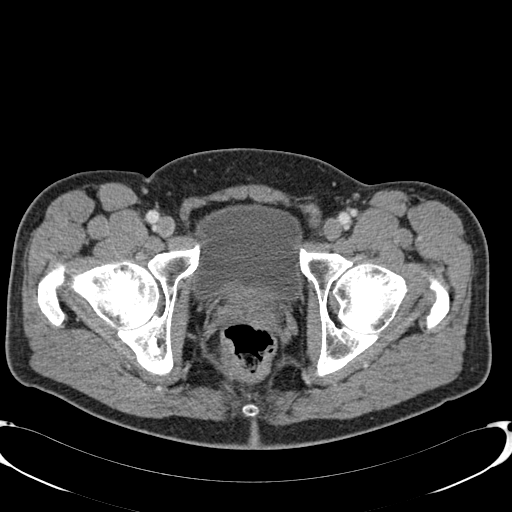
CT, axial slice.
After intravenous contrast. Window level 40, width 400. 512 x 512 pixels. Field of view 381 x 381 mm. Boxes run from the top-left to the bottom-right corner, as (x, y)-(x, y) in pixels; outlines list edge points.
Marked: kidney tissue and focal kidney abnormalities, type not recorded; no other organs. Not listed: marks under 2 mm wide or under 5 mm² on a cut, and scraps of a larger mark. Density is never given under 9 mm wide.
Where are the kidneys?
No kidney is on this slice, which lies roughly 21 cm below the level of the kidneys.
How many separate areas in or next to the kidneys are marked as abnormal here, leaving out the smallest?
None.